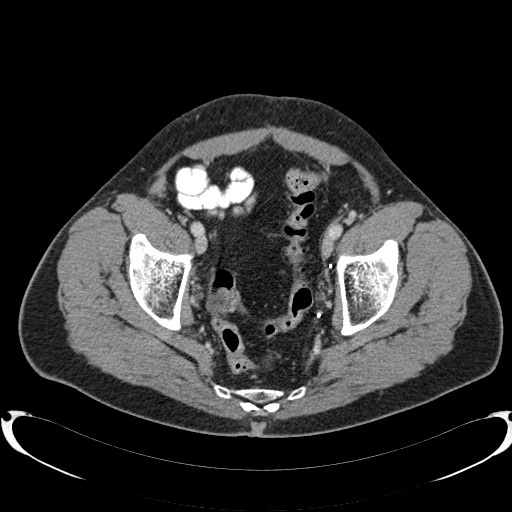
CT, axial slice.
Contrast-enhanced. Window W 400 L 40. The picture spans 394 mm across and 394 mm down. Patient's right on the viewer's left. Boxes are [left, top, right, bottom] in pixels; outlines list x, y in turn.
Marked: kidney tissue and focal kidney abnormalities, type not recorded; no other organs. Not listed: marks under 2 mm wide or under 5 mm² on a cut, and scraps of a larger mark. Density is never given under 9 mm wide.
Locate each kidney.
No kidney is on this slice, which lies about 14 cm below the level of the kidneys.
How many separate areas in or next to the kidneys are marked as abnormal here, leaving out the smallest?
None.